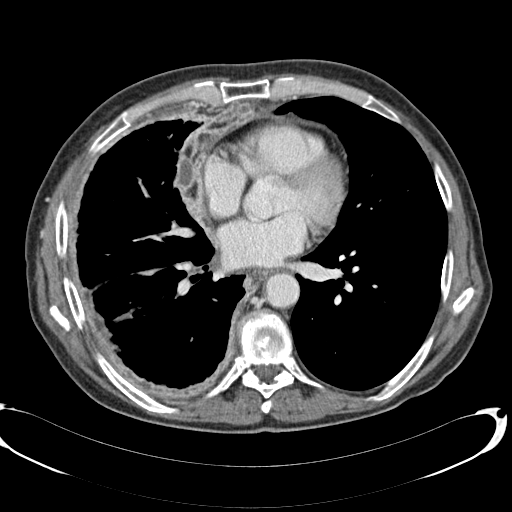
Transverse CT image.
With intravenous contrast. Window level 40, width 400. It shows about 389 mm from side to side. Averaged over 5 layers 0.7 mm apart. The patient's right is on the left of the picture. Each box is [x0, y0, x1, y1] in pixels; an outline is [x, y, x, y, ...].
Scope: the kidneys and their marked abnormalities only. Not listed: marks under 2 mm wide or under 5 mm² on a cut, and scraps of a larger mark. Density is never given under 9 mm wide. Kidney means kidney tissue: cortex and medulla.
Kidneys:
No kidney is on this slice, which lies about 11 cm above the level of the kidney.